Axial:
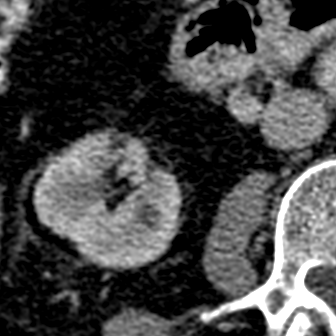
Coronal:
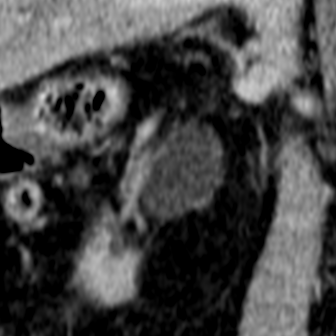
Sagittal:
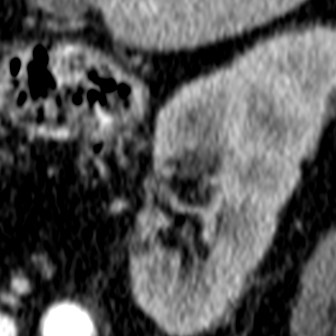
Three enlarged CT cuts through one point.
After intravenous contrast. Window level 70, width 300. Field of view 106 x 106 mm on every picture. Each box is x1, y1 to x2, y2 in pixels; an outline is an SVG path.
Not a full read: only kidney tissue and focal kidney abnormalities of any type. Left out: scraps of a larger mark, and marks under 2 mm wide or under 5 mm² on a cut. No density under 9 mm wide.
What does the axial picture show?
The right renal parenchyma is at x1=30 y1=127 x2=184 y2=271, cut through its lower pole.
[{"finding": "focal abnormality", "kidney": "right", "site": "anterior part", "size": "7 mm", "location": "x1=104 y1=125 x2=126 y2=149"},
{"finding": "focal abnormality", "kidney": "right", "site": "medial part", "size": "8 mm", "location": "x1=134 y1=201 x2=159 y2=230"}]
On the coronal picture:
The right renal parenchyma is at x1=74 y1=223 x2=140 y2=307.
[{"finding": "focal abnormality", "kidney": "right", "size": "9 mm", "notes": "on this cut it lies apart from the kidney tissue, which it reaches on other slices", "location": "x1=65 y1=160 x2=93 y2=193"},
{"finding": "focal abnormality", "kidney": "right", "size": "7 mm", "location": "x1=106 y1=234 x2=126 y2=257"}]
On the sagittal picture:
Right kidney tissue: outline M303 28H335V88L328 96L327 111L318 140L298 175L287 206L280 215L277 234L272 239L264 261L257 268L256 273L244 275L245 291L227 321L202 335H164L150 317L141 310L129 284L130 258L142 255L147 248L145 241L138 235V228L142 220L147 216L160 218L162 225L160 234L163 243L184 264H187L194 256L204 255L207 252L204 233L212 231L215 228V223L212 201V173L201 160L195 156H189L165 173L160 169L155 148V133L161 110L173 99L180 88L199 76L229 64L236 57L268 38Z.
[{"finding": "focal abnormality", "kidney": "right", "site": "anterior lower pole", "size": "7 mm", "location": "x1=124 y1=234 x2=149 y2=257"},
{"finding": "focal abnormality", "kidney": "right", "notes": "smaller than 5 mm in this plane", "location": "x1=182 y1=110 x2=197 y2=124"},
{"finding": "focal abnormality", "kidney": "right", "notes": "smaller than 5 mm in this plane", "location": "x1=241 y1=271 x2=258 y2=286"},
{"finding": "focal abnormality", "kidney": "right", "notes": "partly outside the picture", "location": "x1=324 y1=87 x2=335 y2=113"}]
Axial x1=104 y1=125 x2=126 y2=149, coronal x1=106 y1=234 x2=126 y2=257 and sagittal x1=124 y1=234 x2=149 y2=257 show the same focal abnormality: right kidney, anterior lower pole, transverse 6 mm, AP 7 mm, craniocaudal 6 mm.